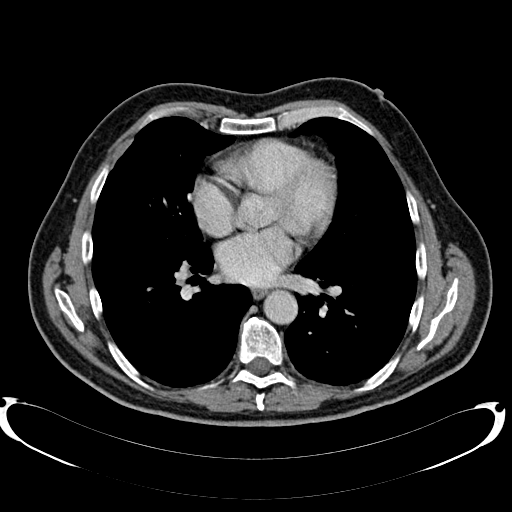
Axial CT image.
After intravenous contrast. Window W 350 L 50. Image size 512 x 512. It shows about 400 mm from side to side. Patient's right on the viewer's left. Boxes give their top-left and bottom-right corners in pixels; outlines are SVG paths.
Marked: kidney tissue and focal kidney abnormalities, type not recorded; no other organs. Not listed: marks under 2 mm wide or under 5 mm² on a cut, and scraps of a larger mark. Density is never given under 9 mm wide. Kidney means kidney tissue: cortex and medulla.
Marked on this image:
This slice is about 10 cm above the level of the kidneys and shows no kidney.